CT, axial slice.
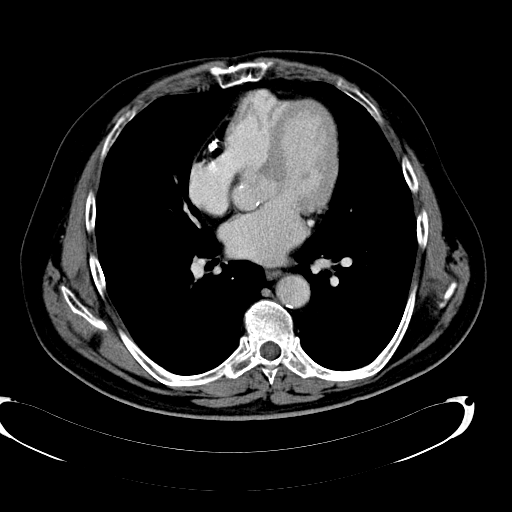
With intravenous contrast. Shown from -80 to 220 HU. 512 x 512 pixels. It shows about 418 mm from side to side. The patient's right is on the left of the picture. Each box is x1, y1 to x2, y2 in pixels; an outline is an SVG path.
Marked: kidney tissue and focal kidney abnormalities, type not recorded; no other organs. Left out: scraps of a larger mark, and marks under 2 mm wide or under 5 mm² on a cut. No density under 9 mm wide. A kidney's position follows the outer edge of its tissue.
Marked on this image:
No kidney is on this slice, which lies about 12 cm above the level of the kidneys.